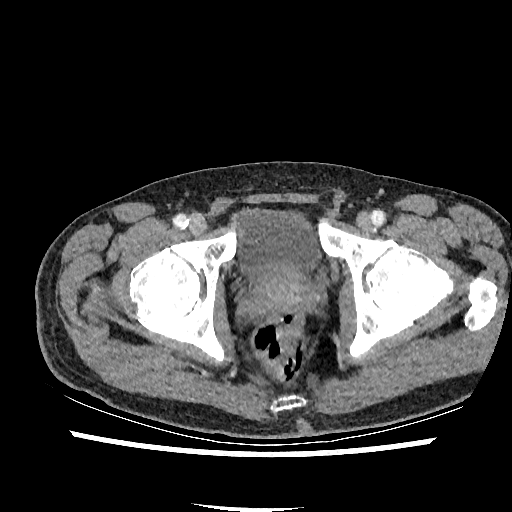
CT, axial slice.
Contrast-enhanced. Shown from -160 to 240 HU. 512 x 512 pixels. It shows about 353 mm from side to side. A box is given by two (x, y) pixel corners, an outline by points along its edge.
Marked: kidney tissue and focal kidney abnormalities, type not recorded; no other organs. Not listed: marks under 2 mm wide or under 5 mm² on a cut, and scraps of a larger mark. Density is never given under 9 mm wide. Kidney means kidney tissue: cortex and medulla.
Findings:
No kidney is on this slice, which lies roughly 19 cm below the level of the kidneys.